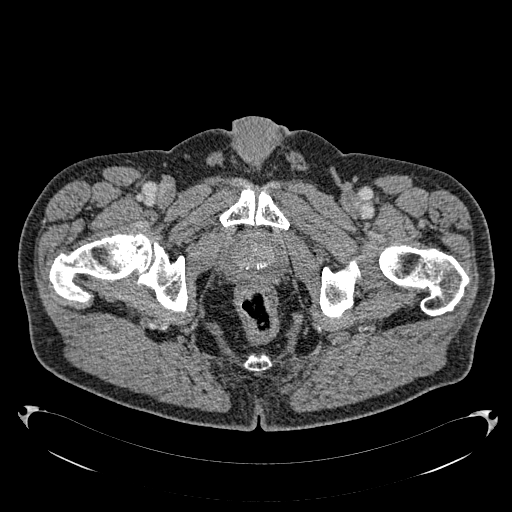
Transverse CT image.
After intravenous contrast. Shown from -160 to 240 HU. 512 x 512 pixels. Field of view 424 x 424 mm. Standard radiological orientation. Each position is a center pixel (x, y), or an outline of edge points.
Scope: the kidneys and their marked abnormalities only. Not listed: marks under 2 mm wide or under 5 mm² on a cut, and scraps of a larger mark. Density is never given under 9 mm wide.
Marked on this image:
No kidney is on this slice, which lies about 20 cm below the level of the kidney.